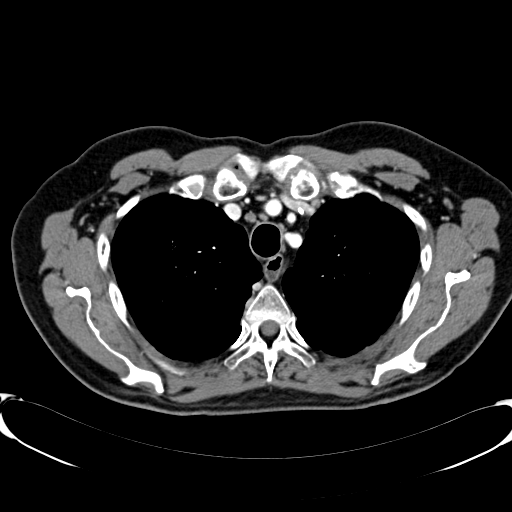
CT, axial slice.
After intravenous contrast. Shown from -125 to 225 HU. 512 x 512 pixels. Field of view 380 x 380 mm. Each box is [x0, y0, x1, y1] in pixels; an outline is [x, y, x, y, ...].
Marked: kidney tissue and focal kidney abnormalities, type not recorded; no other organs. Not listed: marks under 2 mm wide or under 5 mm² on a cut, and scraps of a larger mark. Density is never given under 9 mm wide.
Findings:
The slice lies above the level of the kidneys, by about 25 cm; no kidney tissue is cut.